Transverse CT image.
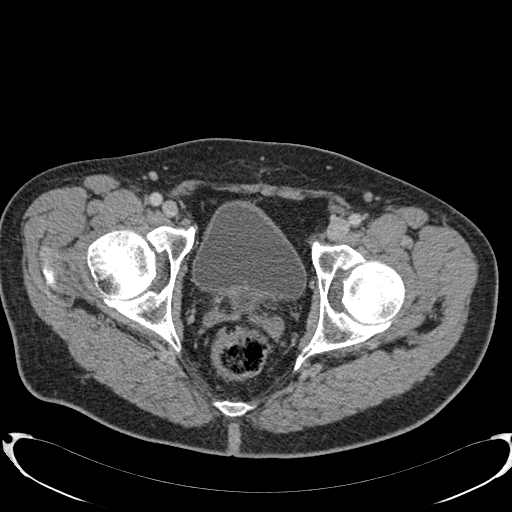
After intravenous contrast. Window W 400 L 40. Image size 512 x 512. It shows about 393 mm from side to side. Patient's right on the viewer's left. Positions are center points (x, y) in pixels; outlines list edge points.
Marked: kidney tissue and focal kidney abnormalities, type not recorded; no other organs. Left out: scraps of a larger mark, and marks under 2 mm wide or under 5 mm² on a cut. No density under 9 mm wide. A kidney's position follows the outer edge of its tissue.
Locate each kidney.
The slice lies below the level of the kidneys, by about 16 cm; no kidney tissue is cut.
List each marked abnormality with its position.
None.